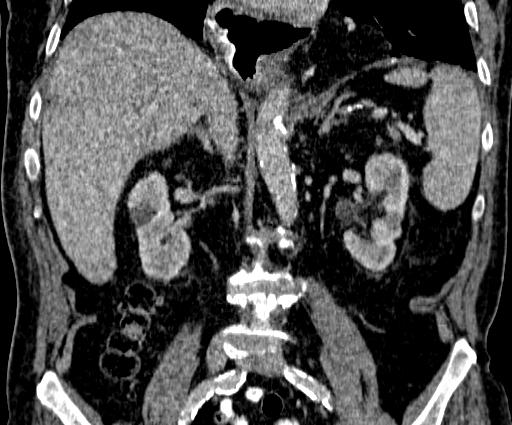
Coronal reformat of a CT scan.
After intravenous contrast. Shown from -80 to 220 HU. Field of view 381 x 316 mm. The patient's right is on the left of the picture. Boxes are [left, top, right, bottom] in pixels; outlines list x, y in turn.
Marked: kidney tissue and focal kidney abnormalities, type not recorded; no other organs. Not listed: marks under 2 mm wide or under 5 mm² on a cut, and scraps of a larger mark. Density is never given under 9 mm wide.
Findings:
Right kidney tissue: outline [153, 171, 158, 171, 165, 176, 165, 180, 168, 187, 169, 205, 173, 212, 174, 220, 184, 228, 185, 232, 190, 238, 191, 244, 189, 258, 186, 264, 182, 270, 170, 280, 164, 280, 162, 278, 153, 278, 145, 274, 138, 250, 138, 235, 136, 226, 148, 224, 150, 220, 156, 215, 157, 211, 153, 210, 148, 206, 137, 206, 130, 210, 127, 202, 131, 195, 133, 187, 147, 173, 151, 173]. Left kidney tissue: [341, 151, 412, 274].
| Finding and side | Description | Size on this cut | Attenuation | Position |
|---|---|---|---|---|
| focal lesion, right kidney | lateral part | 21 by 16 mm | average density 25 HU, lower than the kidney tissue beside it (about 100 HU) | [128, 205, 158, 227] |
The left kidney shows no marked focal lesion here.